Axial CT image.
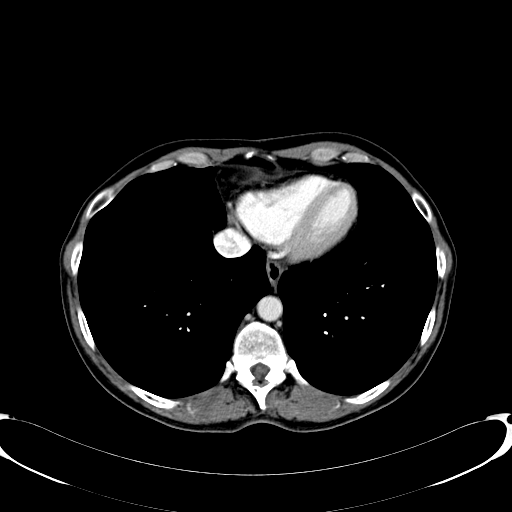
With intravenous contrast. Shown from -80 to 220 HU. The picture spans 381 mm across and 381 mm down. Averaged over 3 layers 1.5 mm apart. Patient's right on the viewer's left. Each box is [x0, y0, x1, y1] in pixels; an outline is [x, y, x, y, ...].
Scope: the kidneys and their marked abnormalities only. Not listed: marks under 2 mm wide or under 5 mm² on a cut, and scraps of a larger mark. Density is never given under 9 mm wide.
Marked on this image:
No kidney is on this slice, which lies roughly 5 cm above the level of the kidneys.